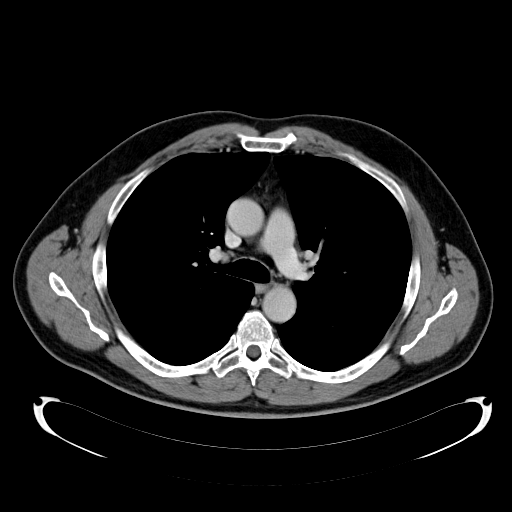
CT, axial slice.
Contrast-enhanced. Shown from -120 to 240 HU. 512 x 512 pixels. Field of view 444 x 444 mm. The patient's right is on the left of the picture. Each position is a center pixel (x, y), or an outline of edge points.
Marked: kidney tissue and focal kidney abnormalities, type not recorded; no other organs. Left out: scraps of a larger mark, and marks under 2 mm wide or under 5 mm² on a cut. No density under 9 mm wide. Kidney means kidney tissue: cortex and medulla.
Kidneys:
The slice lies above the level of the kidneys, by about 19 cm; no kidney tissue is cut.